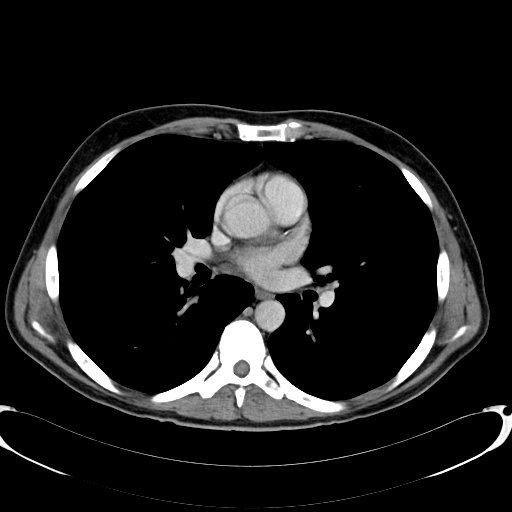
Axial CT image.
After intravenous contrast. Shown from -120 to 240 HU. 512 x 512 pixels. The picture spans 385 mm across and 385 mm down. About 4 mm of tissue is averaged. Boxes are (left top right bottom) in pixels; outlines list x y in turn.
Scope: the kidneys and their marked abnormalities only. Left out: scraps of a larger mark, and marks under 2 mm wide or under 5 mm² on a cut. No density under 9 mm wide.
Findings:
The slice lies above the level of the kidneys, by roughly 15 cm; no kidney tissue is cut.